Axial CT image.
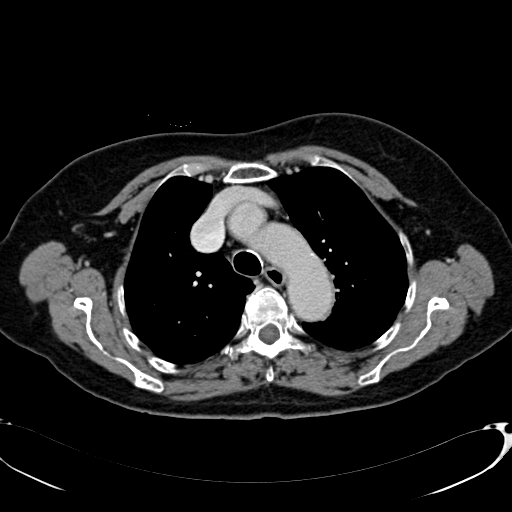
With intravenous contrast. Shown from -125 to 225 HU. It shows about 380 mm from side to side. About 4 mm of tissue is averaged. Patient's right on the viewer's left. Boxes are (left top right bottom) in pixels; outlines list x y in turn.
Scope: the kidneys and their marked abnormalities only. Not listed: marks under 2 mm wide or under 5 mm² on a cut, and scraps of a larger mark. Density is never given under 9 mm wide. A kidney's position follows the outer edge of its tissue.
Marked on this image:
No kidney is on this slice, which lies roughly 20 cm above the level of the kidneys.